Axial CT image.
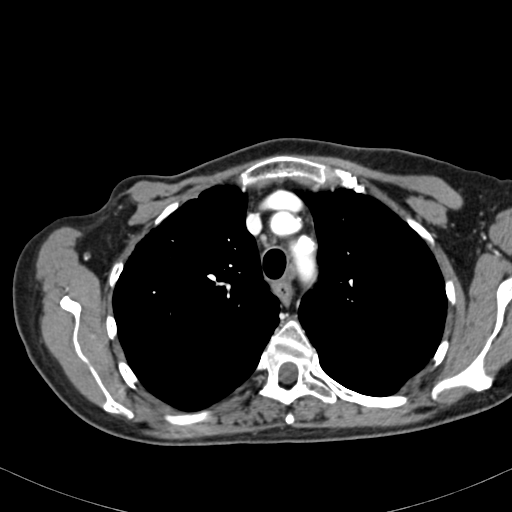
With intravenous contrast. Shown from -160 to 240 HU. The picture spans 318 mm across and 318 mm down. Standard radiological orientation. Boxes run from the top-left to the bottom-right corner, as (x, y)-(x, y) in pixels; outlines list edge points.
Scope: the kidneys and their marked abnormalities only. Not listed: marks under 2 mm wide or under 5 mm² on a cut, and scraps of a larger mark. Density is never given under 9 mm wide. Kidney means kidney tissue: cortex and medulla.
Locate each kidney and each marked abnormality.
This slice is about 19 cm above the level of the kidneys and shows no kidney.